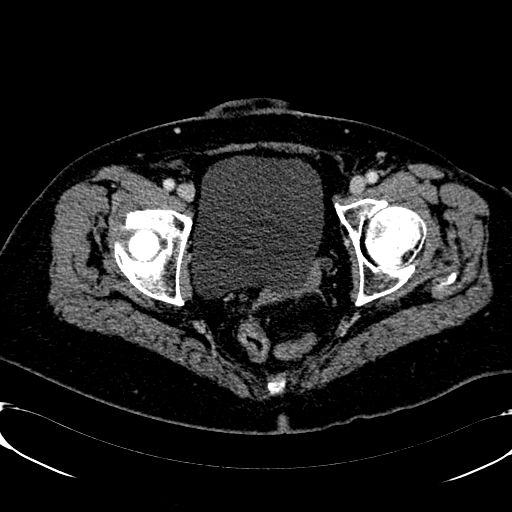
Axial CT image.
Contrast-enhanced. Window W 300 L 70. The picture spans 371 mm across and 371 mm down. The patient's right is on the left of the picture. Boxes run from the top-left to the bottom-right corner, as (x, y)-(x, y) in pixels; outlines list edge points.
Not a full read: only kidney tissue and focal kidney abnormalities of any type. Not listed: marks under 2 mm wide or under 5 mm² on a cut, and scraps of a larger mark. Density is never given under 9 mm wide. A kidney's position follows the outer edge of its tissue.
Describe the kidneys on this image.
This slice is about 15 cm below the level of the kidneys and shows no kidney.